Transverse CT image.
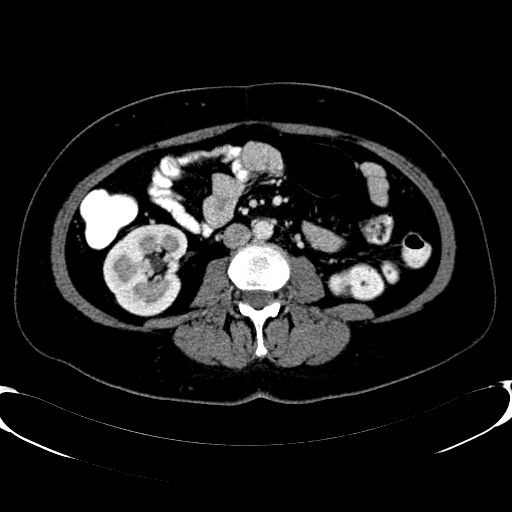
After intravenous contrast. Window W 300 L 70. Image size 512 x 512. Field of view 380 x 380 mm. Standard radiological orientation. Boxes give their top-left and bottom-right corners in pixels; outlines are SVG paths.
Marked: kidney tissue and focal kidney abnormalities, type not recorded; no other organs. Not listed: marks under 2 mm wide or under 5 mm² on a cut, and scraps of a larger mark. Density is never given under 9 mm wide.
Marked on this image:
Right kidney tissue: outline M156 224L171 225L183 231L188 238V246L186 251L176 265L178 272L177 276L180 279V292L171 305L161 313L154 316H138L124 309L120 305L104 280L103 265L110 249L120 239L138 228L146 225Z. The left kidney is absent.
No lesion is recorded in the right kidney on this cut.